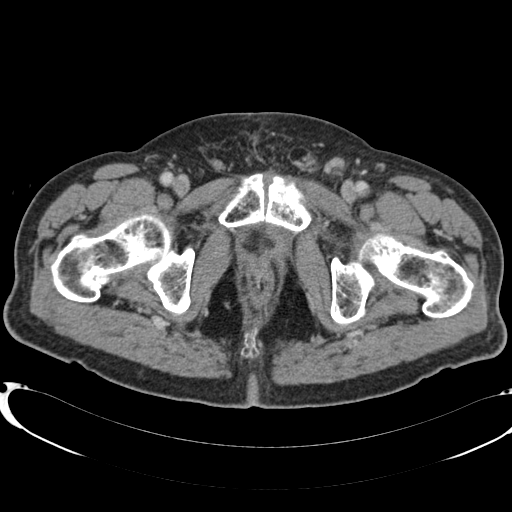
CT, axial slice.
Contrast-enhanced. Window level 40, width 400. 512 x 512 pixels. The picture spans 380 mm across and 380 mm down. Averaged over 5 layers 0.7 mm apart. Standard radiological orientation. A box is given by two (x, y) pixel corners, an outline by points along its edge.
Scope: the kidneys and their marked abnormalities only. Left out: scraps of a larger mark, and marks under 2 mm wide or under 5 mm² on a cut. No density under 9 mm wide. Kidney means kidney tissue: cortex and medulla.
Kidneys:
This slice is about 17 cm below the level of the kidney and shows no kidney.